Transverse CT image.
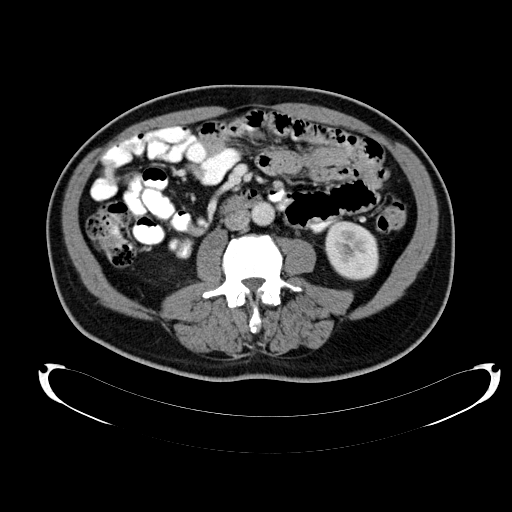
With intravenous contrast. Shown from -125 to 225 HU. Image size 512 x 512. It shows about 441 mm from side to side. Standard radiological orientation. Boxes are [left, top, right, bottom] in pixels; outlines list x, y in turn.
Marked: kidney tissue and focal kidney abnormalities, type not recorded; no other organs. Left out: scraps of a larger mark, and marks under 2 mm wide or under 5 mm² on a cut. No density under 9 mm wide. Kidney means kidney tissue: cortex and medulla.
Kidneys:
This cut lies at the very end of the right kidney. Left kidney tissue: [323, 219, 380, 282], cut through its lower third.
No focal abnormality is marked in the left kidney on this image.